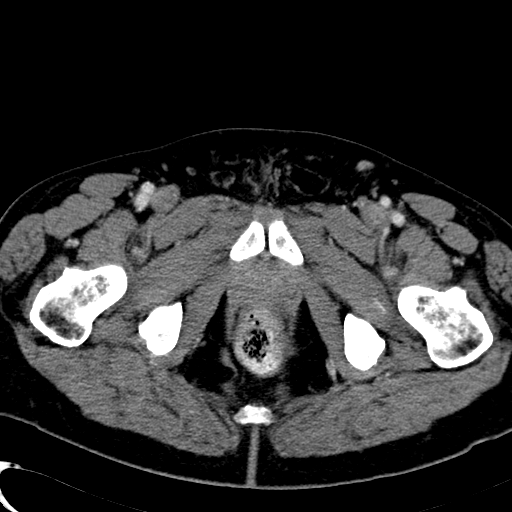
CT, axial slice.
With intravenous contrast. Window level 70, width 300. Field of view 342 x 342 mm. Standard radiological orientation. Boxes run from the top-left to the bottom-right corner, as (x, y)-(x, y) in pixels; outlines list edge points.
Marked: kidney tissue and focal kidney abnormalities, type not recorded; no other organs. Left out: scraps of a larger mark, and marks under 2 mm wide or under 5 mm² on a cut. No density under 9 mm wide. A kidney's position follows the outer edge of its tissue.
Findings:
This slice is roughly 18 cm below the level of the kidneys and shows no kidney.